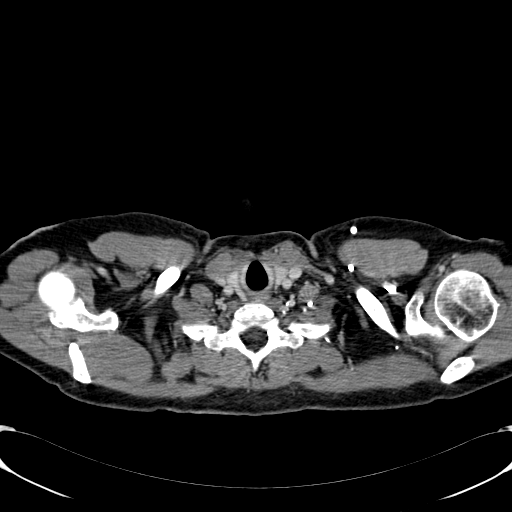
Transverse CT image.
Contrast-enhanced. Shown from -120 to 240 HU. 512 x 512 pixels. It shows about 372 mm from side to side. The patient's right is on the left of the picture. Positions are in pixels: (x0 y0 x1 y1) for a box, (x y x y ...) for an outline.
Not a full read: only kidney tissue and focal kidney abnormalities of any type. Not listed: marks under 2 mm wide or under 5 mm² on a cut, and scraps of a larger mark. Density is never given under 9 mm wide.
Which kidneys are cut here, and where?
No kidney is on this slice, which lies roughly 23 cm above the level of the kidneys.
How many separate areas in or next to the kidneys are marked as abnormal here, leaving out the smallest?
None.